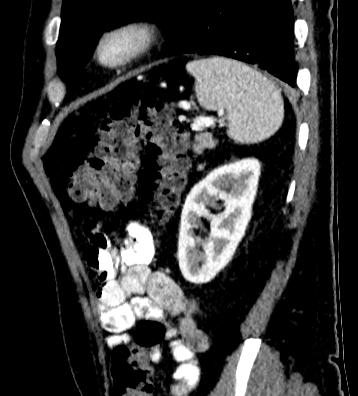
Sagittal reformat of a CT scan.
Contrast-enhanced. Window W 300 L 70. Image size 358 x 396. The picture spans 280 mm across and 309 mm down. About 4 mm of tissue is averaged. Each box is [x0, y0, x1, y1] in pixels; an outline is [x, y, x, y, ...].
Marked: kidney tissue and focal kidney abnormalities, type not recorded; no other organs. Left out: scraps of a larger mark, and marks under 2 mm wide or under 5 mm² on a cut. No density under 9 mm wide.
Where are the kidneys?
Left kidney [175, 155, 262, 286].
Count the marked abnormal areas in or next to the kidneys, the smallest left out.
None.
No focal abnormality is marked in the left kidney on this image.